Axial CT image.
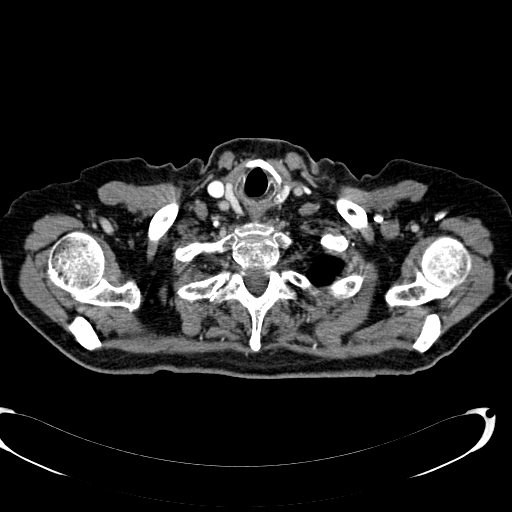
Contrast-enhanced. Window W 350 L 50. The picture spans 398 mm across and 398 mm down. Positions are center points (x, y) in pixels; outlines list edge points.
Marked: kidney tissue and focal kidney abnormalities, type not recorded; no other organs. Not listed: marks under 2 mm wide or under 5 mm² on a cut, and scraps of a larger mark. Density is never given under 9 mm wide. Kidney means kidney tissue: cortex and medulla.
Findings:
No kidney is on this slice, which lies about 25 cm above the level of the kidneys.